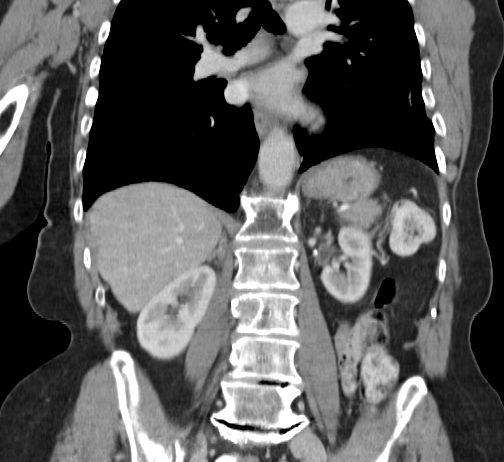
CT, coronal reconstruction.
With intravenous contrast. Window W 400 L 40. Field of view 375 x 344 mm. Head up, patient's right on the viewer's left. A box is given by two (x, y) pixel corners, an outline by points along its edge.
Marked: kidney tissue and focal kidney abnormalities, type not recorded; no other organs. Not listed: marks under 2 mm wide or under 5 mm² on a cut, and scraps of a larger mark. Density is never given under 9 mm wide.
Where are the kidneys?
Right kidney tissue: outline (201, 266) (209, 266) (214, 271) (216, 280) (213, 296) (210, 301) (208, 309) (194, 329) (190, 342) (174, 357) (170, 359) (159, 359) (154, 357) (146, 351) (137, 336) (137, 321) (140, 313) (143, 310) (143, 307) (154, 296) (180, 275) (188, 270) (199, 268). Left kidney tissue: outline (348, 227) (359, 229) (370, 241) (371, 244) (369, 252) (371, 267) (368, 285) (363, 296) (354, 302) (348, 302) (336, 298) (331, 292) (329, 292) (322, 279) (322, 273) (325, 268) (334, 268) (343, 273) (348, 271) (346, 270) (346, 264) (350, 264) (352, 262) (352, 259) (341, 248) (339, 242) (340, 232).
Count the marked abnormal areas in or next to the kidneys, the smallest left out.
None.
No lesion is recorded in either kidney on this cut.